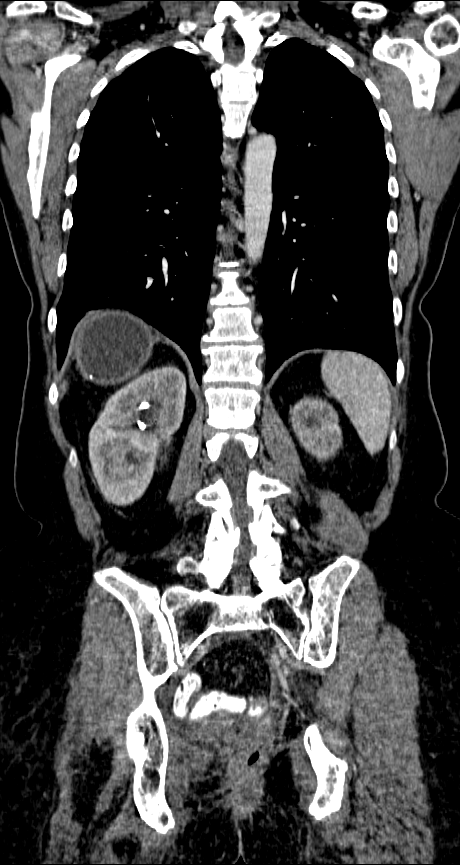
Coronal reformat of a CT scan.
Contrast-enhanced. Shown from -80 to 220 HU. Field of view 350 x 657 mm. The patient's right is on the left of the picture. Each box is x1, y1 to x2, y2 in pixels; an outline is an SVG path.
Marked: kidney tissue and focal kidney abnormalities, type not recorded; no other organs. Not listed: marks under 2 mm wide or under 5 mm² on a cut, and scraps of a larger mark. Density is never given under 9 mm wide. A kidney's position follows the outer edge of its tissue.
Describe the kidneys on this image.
Right kidney tissue: outline M165 365H170L178 369L186 379L184 415L176 432L160 444V448L155 461L154 472L150 475V484L147 489V492L143 496L130 503H116L103 496L96 475L93 473L89 454V433L96 423L106 401L116 391L129 381H132L151 369H157Z. Left kidney tissue: outline M304 397H316L318 399H321L336 411L342 440L332 460L329 462H321L313 456H310L306 452L298 435L295 432L293 425L290 422V414L292 412V409Z.
No focal abnormality is marked in either kidney on this image.